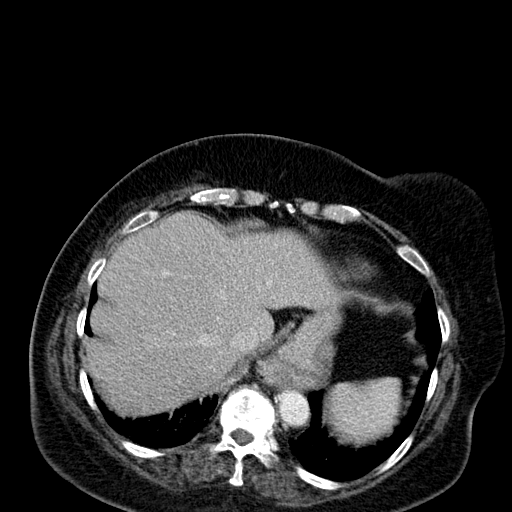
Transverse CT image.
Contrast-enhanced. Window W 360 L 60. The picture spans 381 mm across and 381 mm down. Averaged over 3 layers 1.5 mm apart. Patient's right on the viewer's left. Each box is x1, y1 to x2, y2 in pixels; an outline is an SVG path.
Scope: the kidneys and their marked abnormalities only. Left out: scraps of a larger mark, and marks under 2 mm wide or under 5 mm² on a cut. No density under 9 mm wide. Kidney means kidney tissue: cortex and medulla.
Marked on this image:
No kidney is on this slice, which lies about 3 cm above the level of the kidneys.